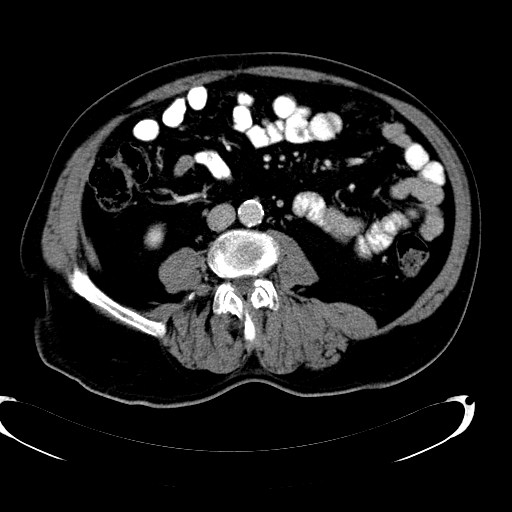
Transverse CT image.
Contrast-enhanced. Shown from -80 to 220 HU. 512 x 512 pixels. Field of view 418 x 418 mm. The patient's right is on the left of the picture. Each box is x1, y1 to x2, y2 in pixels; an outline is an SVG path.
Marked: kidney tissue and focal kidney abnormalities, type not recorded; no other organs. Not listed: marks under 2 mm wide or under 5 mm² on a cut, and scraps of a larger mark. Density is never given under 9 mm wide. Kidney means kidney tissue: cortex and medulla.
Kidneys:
Right kidney x1=144 y1=221 x2=166 y2=251, at the level of its lower pole. The left kidney is not seen on this cut.